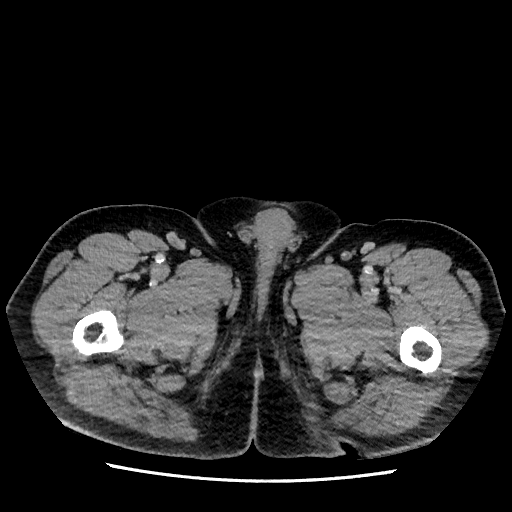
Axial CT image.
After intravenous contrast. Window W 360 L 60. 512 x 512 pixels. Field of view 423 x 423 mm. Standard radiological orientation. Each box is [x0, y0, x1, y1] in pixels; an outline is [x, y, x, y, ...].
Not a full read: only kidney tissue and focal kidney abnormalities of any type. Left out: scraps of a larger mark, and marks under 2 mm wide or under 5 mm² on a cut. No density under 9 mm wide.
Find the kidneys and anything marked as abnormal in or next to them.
The slice lies below the level of the kidneys, by about 22 cm; no kidney tissue is cut.